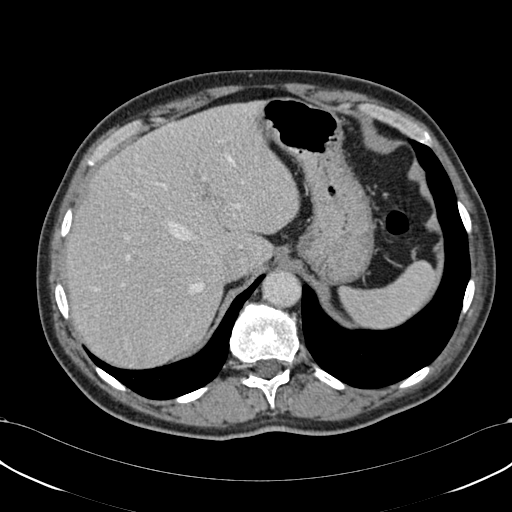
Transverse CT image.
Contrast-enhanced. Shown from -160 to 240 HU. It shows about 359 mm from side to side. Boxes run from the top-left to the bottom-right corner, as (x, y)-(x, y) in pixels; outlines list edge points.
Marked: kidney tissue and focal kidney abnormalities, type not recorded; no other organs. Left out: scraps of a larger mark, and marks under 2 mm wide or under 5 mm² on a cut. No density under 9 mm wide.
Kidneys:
The slice lies above the level of the kidneys, by roughly 4 cm; no kidney tissue is cut.